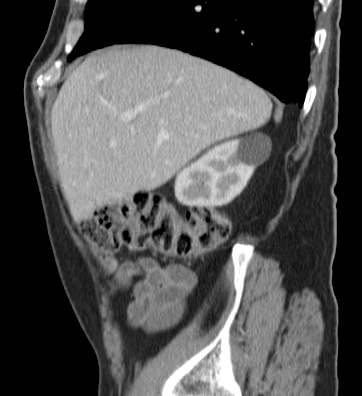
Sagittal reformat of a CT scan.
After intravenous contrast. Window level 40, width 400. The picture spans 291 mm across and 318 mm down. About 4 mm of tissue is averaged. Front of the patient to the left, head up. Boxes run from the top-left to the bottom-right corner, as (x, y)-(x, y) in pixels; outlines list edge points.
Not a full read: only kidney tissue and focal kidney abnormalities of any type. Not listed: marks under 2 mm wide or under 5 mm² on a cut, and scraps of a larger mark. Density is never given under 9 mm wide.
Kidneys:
Right kidney tissue: outline (236, 138) (240, 138) (236, 154) (237, 158) (249, 166) (256, 167) (246, 187) (241, 193) (230, 203) (222, 204) (219, 206) (188, 206) (181, 204) (174, 194) (176, 177) (178, 173) (181, 170) (187, 168) (212, 148).
| Finding | Site and notes | Size | Density | Location |
|---|---|---|---|---|
| abnormality, right kidney | posterior part | 3.1 x 2.7 cm | about 10 HU inside, close to water in density | (235, 131)-(272, 167) |